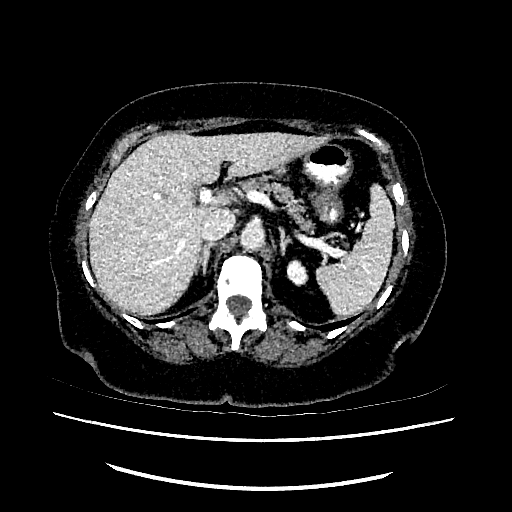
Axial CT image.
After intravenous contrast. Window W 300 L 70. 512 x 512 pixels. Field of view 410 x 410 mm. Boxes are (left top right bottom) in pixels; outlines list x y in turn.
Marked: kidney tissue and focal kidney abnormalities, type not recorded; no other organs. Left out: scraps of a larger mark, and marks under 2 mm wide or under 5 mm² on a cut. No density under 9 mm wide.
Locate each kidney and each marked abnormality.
The right kidney is not seen on this cut. Left kidney (285 258 310 288), cut through its upper third.
No focal abnormality is marked in the left kidney on this image.